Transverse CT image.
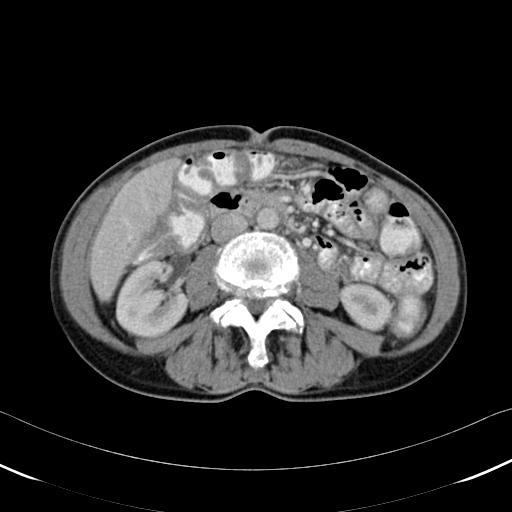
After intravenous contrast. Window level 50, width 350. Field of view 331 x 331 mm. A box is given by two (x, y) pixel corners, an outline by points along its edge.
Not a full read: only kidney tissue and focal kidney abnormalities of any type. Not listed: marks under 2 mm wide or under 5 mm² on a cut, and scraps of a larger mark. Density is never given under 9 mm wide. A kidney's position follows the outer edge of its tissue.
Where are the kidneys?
Right kidney (114, 259)-(189, 339), cut through its mid portion. The left renal parenchyma is at (340, 283)-(393, 335); the slice crosses its lower pole.
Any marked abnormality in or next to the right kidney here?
No. No focal abnormality is marked in the right kidney on this image.
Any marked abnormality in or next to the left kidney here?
No. No focal abnormality is marked in the left kidney on this image.